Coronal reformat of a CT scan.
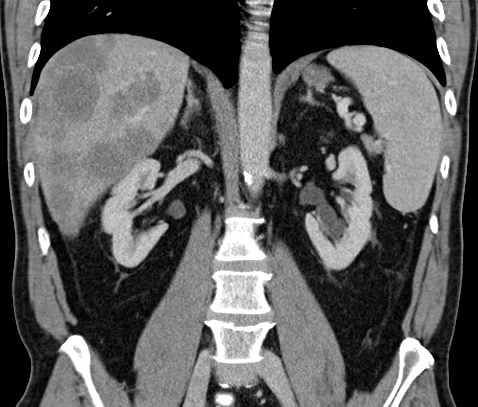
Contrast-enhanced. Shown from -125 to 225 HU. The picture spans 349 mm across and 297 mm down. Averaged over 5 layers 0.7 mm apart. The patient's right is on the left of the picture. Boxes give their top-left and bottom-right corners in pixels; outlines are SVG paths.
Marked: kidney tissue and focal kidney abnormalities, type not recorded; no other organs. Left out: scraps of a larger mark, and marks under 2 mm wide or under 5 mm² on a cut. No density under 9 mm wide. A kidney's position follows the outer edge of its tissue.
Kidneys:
Right kidney tissue: x1=100 y1=157 x2=169 y2=270. Left kidney tissue: outline M348 147H355L360 151L367 163L368 172L370 174L372 183L371 197L373 204L371 217V234L360 252L347 267L340 270H333L328 268L323 263L319 254L316 251L305 227V216L307 214H314L318 216L320 220L321 229L328 239L333 243L337 242L344 236L345 229L348 226L346 205L351 196L350 192L353 190L354 187L347 179L334 178V174H336L338 170L339 153Z.
| Finding and side | Description | Size on this cut | Attenuation | Position |
|---|---|---|---|---|
| area marked in the renal sinus, left kidney | like every area marked in the sinus, possibly part of the collecting system rather than a lesion | - | - | x1=317 y1=207 x2=336 y2=221 |
| area marked in the renal sinus, left kidney | - | - | - | x1=332 y1=178 x2=345 y2=185 |
| area marked in the renal sinus, left kidney | - | - | - | x1=339 y1=192 x2=352 y2=200 |
No focal abnormality is marked in the right kidney on this image.